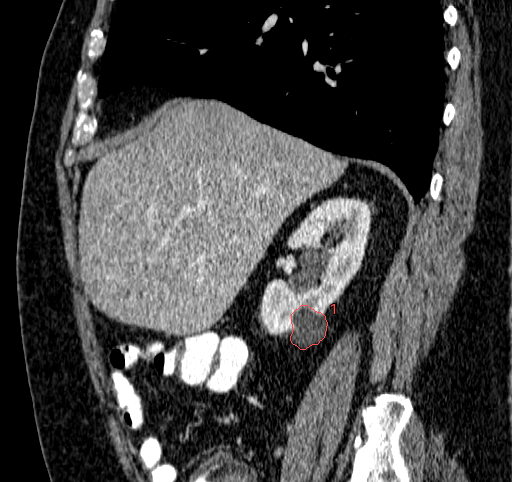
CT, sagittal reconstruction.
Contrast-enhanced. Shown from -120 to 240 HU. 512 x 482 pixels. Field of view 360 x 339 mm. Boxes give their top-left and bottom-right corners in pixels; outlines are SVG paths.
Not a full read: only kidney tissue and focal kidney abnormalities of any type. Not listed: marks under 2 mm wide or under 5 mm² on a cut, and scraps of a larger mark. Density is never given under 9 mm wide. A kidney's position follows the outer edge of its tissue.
Right kidney tissue: outline M330 198H359L367 203L370 207L371 220L368 222L367 243L360 268L341 295L324 311V316H321L320 314H316L306 307H303L293 316V335L289 331H286L284 333H272L265 327L262 318V303L267 286L274 279H282L293 294H296L298 292H305L309 288H317L323 282L324 276L329 267L331 250L335 249L344 239V223L342 222L328 233H325L319 243H313L311 245H292V237L303 220L316 207Z.
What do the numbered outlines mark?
1. Abnormality of the right kidney, lower pole, 29 mm, about 5 HU inside, darker than the nearby kidney tissue (about 140 HU).